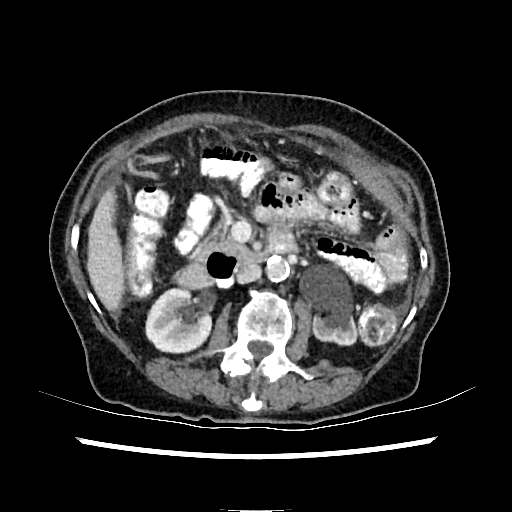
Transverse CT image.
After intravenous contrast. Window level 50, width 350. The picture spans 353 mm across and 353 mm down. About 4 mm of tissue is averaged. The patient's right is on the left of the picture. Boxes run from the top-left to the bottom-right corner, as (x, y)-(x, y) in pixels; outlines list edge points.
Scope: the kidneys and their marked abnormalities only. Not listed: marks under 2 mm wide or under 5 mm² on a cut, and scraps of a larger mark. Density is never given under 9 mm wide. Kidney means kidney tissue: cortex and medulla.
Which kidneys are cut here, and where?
The right renal parenchyma is at (144, 287)-(214, 354), at the level of its interpolar region. The left renal parenchyma is at (312, 314)-(359, 347).
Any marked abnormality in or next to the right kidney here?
No. No focal abnormality is recorded in the right kidney on this cut.
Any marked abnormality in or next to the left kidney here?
No. No focal abnormality is recorded in the left kidney on this cut.